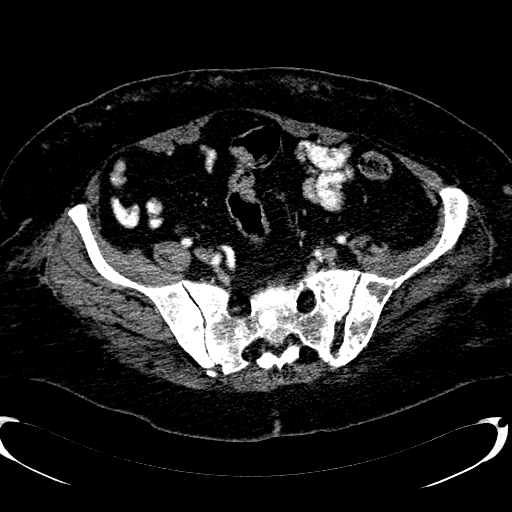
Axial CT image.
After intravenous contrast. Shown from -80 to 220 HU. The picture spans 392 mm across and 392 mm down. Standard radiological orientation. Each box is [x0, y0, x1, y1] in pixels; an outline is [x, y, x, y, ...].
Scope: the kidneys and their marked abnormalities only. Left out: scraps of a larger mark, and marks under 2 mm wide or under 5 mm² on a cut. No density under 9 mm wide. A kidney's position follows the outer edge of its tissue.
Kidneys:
No kidney is on this slice, which lies roughly 10 cm below the level of the kidneys.